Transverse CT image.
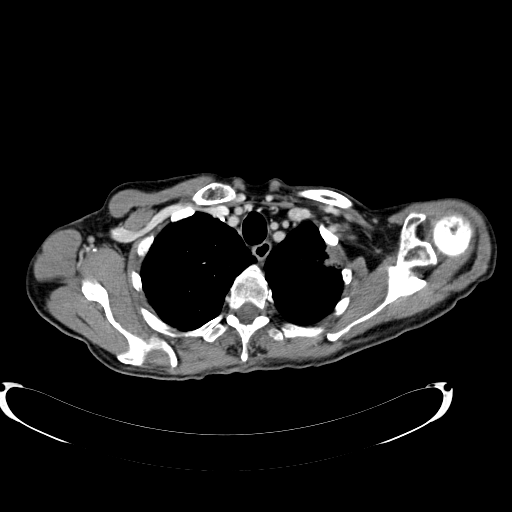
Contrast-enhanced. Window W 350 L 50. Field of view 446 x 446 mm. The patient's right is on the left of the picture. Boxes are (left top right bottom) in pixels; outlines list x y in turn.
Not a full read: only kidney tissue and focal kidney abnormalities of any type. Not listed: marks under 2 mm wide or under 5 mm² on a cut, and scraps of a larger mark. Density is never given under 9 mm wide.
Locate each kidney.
This slice is about 26 cm above the level of the kidneys and shows no kidney.
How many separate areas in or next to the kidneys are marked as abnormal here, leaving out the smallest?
None.